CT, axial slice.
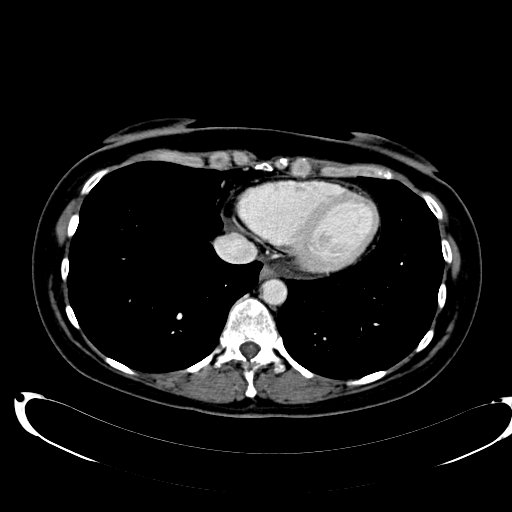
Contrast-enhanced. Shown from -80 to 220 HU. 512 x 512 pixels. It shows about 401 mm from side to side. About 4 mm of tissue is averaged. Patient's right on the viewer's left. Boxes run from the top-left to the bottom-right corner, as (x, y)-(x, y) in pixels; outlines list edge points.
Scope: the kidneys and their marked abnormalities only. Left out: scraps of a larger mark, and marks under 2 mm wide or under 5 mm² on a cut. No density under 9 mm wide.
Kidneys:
The slice lies above the level of the kidneys, by about 6 cm; no kidney tissue is cut.